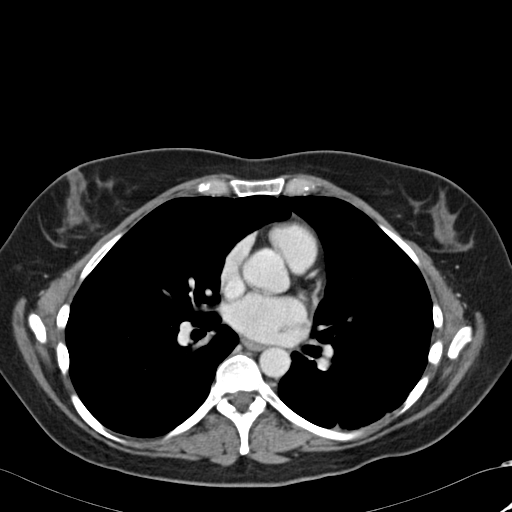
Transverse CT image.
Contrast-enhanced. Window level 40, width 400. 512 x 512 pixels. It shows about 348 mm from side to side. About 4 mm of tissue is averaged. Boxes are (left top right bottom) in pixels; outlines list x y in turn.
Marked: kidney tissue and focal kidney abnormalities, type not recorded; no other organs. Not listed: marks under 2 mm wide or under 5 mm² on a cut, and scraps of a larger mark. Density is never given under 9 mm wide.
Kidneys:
This slice is roughly 12 cm above the level of the kidneys and shows no kidney.